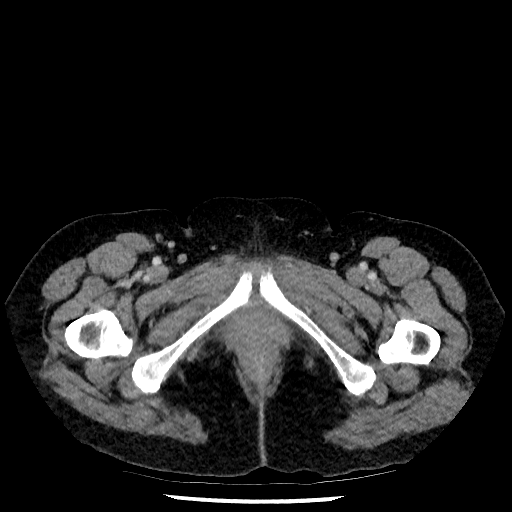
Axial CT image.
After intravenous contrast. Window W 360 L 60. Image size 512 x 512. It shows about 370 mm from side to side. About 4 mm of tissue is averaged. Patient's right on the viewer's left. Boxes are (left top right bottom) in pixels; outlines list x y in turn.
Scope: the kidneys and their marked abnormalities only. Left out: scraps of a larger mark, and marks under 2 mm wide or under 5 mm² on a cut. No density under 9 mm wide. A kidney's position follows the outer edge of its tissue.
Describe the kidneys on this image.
The slice lies below the level of the kidneys, by roughly 19 cm; no kidney tissue is cut.